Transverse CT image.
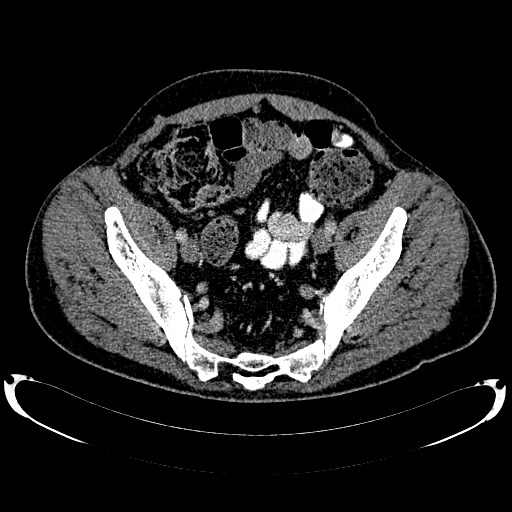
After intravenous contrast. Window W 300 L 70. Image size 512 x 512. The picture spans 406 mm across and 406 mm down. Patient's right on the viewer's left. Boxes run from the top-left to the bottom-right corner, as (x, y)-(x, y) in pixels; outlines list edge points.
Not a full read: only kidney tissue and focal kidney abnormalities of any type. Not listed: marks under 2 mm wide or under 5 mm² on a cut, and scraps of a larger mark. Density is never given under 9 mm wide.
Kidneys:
The slice lies below the level of the kidneys, by about 12 cm; no kidney tissue is cut.